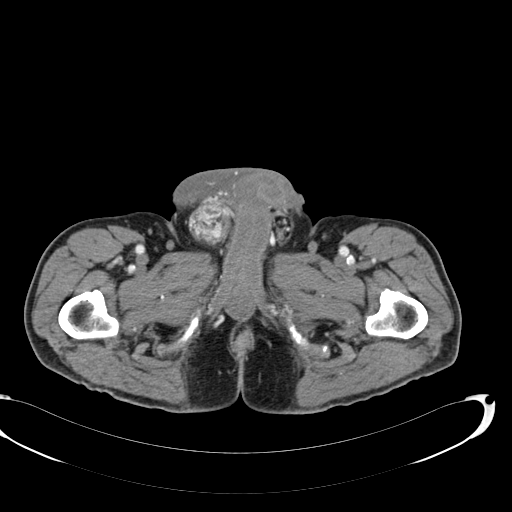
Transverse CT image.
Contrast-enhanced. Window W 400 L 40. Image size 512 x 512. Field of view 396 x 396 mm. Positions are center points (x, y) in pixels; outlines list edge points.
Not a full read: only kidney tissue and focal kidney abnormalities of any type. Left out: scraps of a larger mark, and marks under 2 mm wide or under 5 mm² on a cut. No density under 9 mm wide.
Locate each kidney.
This slice is about 23 cm below the level of the kidney and shows no kidney.
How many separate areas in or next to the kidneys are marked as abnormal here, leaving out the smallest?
None.